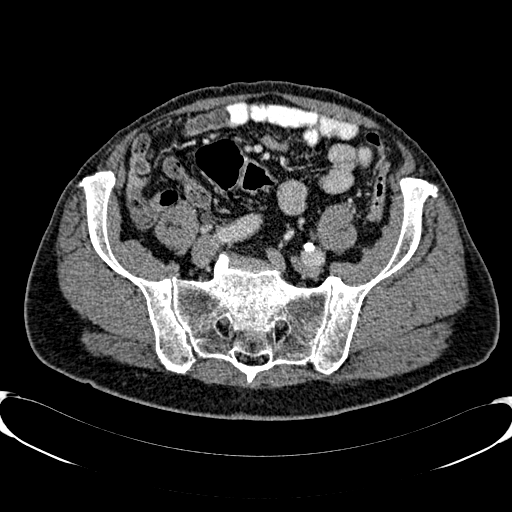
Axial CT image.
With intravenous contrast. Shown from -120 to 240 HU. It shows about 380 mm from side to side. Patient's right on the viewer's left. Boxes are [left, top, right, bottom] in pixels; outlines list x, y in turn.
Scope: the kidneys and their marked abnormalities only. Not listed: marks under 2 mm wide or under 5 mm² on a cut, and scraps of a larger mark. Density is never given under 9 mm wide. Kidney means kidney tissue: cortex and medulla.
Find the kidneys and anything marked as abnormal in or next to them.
This slice is roughly 7 cm below the level of the kidneys and shows no kidney.